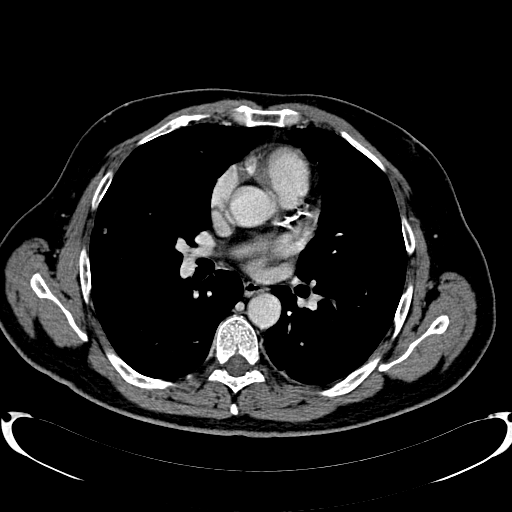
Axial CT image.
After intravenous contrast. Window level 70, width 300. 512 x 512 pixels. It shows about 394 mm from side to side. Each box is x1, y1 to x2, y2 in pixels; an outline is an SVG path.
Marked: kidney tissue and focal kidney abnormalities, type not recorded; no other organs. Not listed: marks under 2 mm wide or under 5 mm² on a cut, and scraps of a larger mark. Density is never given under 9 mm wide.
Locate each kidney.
This slice is roughly 13 cm above the level of the kidneys and shows no kidney.
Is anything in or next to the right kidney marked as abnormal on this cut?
No.
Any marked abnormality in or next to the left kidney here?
No.